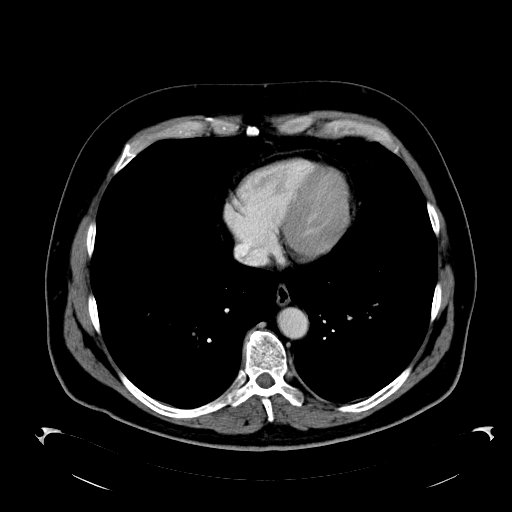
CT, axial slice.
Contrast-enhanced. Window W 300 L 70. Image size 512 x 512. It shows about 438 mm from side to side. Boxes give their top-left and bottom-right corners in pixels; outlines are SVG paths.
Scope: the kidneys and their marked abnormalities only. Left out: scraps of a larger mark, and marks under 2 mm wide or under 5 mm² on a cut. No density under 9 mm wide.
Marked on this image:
No kidney is on this slice, which lies about 9 cm above the level of the kidneys.